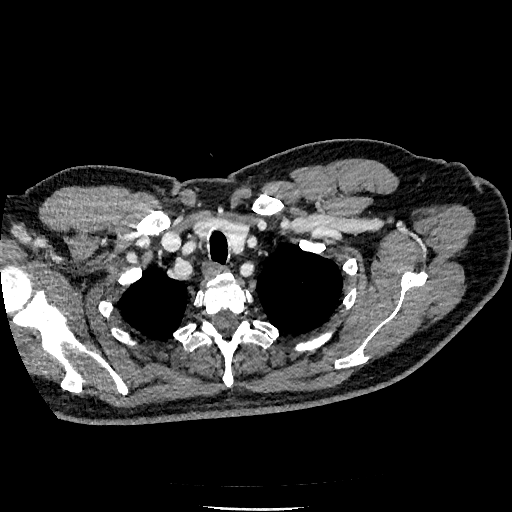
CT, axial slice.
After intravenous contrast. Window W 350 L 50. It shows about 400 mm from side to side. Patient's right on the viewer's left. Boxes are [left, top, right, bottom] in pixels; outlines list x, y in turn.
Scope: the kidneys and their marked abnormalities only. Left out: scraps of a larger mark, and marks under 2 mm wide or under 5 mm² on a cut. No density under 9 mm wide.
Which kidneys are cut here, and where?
The slice lies above the level of the kidney, by roughly 22 cm; no kidney tissue is cut.
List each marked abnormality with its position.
None.